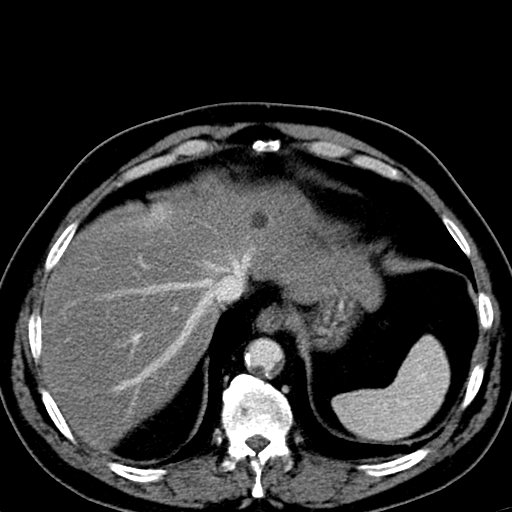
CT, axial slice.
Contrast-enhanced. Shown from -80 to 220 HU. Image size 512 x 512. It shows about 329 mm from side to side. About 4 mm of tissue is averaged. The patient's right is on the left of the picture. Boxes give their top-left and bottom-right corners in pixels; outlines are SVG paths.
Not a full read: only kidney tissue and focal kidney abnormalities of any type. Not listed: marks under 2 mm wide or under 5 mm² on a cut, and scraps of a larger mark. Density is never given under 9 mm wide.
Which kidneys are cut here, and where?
No kidney is on this slice, which lies about 3 cm above the level of the kidneys.
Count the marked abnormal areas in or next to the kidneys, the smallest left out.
None.